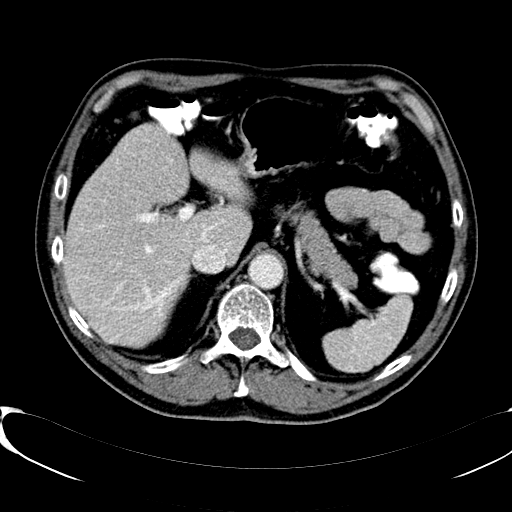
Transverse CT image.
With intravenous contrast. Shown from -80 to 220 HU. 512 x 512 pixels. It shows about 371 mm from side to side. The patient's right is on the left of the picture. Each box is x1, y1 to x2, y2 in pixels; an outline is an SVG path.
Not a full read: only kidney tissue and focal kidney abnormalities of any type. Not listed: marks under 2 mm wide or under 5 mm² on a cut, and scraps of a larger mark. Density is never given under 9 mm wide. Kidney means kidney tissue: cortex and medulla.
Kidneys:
This slice is less than 3 cm above the level of the kidneys and shows no kidney.